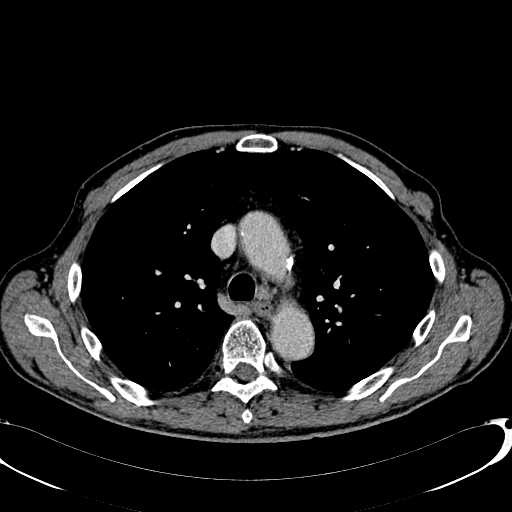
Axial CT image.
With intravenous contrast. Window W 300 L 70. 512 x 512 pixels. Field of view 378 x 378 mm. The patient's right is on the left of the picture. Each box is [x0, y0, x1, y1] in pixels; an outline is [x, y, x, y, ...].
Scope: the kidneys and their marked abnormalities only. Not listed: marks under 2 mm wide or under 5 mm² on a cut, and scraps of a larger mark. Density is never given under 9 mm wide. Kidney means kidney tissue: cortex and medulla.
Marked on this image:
This slice is roughly 21 cm above the level of the kidneys and shows no kidney.